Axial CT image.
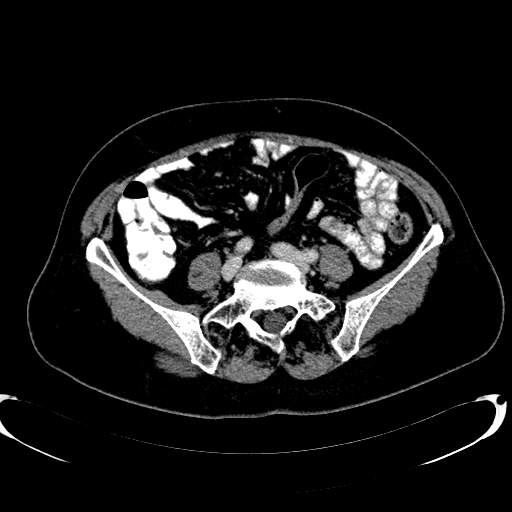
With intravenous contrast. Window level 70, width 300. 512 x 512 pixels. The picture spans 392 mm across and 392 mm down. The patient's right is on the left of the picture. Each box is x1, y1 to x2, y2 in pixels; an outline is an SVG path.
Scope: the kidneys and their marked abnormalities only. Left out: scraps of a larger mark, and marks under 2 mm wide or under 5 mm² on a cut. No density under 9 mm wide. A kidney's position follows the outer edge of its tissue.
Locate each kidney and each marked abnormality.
The slice lies below the level of the kidneys, by roughly 4 cm; no kidney tissue is cut.